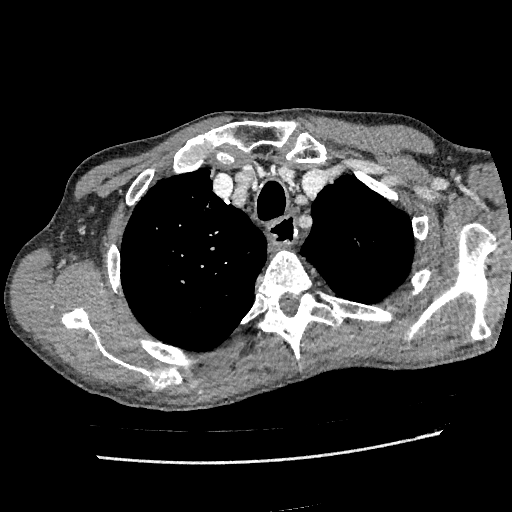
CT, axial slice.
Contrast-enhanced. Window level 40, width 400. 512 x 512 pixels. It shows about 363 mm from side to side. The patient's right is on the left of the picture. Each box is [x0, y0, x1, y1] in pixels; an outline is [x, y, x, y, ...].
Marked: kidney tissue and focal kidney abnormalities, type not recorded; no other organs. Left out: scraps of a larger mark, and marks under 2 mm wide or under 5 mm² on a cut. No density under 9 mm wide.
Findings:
No kidney is on this slice, which lies roughly 18 cm above the level of the kidneys.